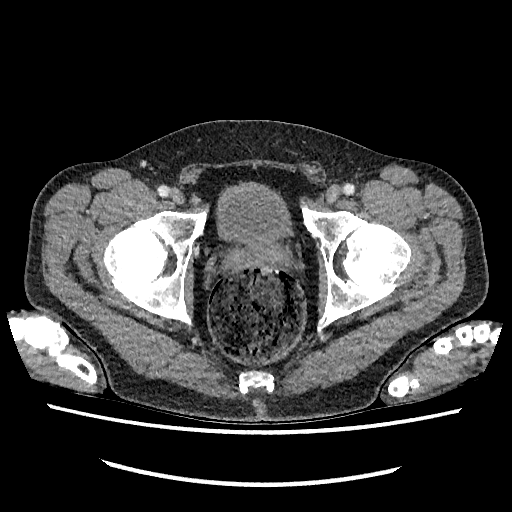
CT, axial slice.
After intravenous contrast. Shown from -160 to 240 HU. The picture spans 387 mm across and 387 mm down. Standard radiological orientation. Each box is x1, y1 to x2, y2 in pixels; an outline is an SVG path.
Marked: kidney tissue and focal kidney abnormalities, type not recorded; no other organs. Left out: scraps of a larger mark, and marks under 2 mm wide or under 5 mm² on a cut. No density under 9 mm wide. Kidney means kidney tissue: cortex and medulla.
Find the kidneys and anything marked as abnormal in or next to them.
No kidney is on this slice, which lies about 18 cm below the level of the kidney.